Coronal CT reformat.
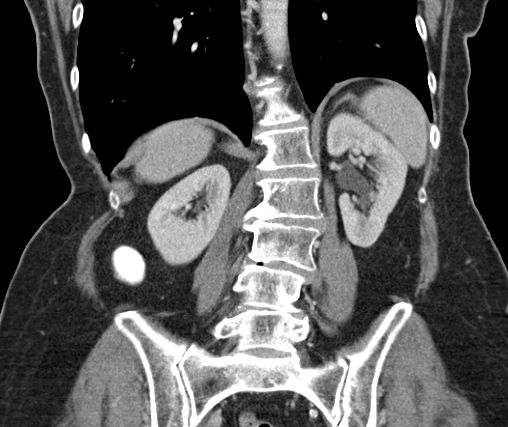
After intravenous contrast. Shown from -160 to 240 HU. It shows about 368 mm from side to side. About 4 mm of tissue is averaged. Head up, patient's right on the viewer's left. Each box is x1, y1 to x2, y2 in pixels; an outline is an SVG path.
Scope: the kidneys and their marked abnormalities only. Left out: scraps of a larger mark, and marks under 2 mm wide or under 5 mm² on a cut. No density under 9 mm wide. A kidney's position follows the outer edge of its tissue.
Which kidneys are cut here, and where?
Right kidney tissue: outline M213 164L224 165L227 168L231 177V190L228 199V205L220 223L219 230L209 243V245L190 262L183 265H170L158 254L147 226V218L152 208L167 190L181 179L195 171Z. Left kidney tissue: outline M343 113L353 114L365 122L375 131L388 139L402 154L407 162V178L405 188L400 199L387 219L381 235L368 248H361L354 245L348 239L343 224V219L339 206V198L343 194L349 195L353 206L362 214L367 216L370 208L373 205L370 197L376 188V176L381 170L376 167L372 169L368 168V165H373L375 162L372 159L368 158L360 148L349 149L339 156H333L328 151L326 138L328 131V122L334 117Z.
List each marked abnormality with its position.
No focal abnormality is marked in the right kidney on this image.